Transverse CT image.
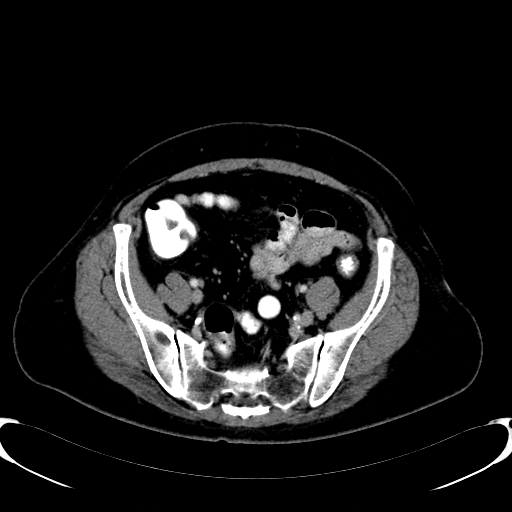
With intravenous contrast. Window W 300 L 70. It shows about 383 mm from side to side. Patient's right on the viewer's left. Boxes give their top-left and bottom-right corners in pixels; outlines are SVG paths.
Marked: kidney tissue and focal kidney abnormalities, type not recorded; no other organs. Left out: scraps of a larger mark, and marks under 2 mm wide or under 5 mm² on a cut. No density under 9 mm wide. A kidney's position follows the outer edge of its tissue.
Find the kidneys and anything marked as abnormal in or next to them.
This slice is about 8 cm below the level of the kidneys and shows no kidney.